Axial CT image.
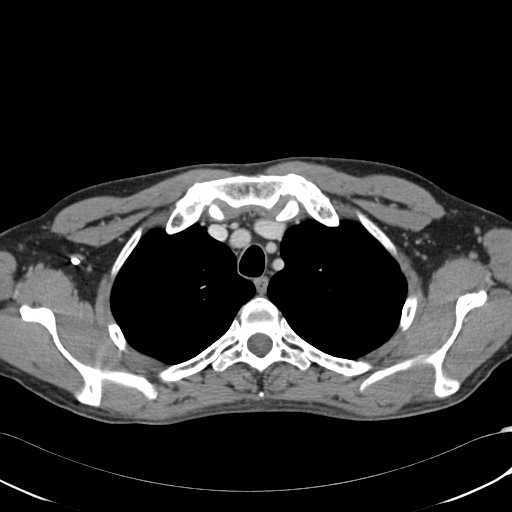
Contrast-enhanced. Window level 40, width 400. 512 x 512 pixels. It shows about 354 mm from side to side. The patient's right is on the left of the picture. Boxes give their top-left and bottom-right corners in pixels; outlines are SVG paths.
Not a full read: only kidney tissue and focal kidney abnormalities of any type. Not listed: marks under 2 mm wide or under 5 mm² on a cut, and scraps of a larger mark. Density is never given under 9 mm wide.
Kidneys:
No kidney is on this slice, which lies roughly 26 cm above the level of the kidneys.